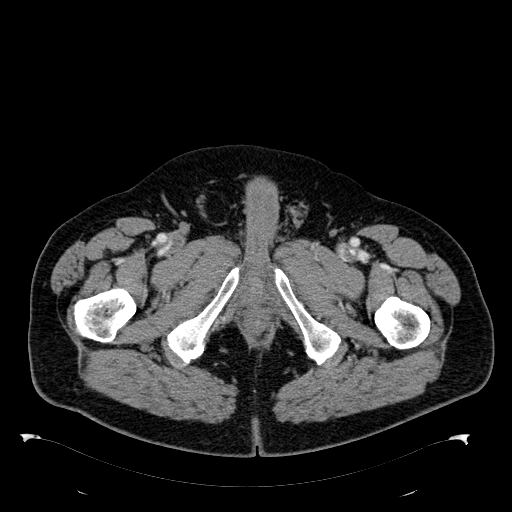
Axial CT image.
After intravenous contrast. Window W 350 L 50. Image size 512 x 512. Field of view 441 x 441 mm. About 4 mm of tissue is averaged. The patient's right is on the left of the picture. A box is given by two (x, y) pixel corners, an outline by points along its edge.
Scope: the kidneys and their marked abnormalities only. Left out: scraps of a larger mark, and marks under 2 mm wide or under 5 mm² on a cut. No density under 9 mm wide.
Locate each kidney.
This slice is roughly 23 cm below the level of the kidneys and shows no kidney.
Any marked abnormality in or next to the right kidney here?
No.
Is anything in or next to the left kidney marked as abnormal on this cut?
No.